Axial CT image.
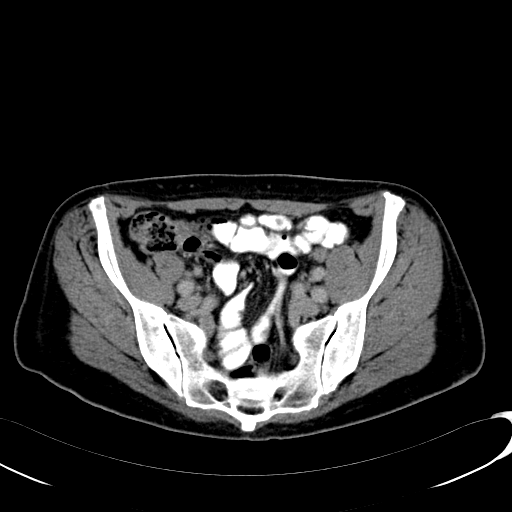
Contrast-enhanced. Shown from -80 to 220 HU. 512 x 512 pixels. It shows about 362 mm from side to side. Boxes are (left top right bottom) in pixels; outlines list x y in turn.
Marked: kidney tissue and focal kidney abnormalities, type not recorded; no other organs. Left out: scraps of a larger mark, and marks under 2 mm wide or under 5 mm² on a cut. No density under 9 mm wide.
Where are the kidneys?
The slice lies below the level of the kidneys, by roughly 11 cm; no kidney tissue is cut.
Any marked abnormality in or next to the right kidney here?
No.
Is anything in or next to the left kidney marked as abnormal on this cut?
No.